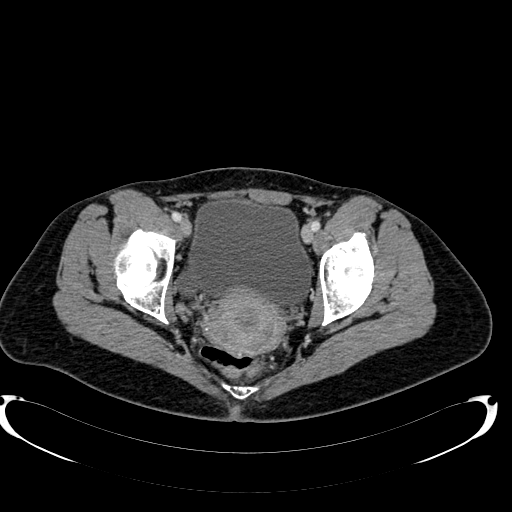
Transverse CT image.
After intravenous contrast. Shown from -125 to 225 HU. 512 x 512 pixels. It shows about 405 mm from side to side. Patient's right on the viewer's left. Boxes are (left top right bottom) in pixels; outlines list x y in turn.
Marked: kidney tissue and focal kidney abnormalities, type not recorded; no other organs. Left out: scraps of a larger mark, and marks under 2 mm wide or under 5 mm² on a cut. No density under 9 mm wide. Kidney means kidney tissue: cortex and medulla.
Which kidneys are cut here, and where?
The slice lies below the level of the kidney, by about 15 cm; no kidney tissue is cut.
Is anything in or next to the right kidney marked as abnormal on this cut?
No.
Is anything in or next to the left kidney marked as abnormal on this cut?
No.